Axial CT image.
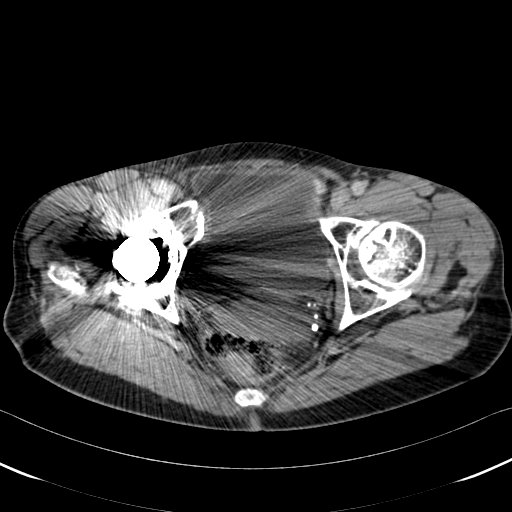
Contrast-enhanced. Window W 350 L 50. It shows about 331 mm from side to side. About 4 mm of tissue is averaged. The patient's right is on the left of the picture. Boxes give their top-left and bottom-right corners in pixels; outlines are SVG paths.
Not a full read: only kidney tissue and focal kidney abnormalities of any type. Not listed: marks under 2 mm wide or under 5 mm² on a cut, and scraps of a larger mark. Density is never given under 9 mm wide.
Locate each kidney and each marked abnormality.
No kidney is on this slice, which lies about 10 cm below the level of the kidneys.